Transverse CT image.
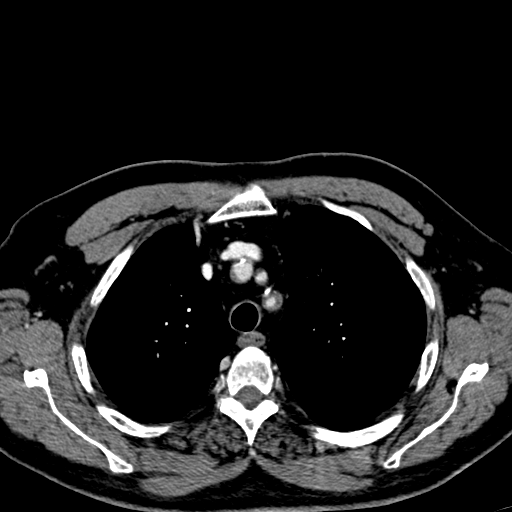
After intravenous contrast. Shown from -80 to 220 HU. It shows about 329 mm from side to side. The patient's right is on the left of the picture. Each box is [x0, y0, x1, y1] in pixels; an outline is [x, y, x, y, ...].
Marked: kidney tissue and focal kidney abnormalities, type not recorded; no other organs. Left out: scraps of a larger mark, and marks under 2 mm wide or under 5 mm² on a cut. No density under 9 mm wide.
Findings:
The slice lies above the level of the kidneys, by about 18 cm; no kidney tissue is cut.